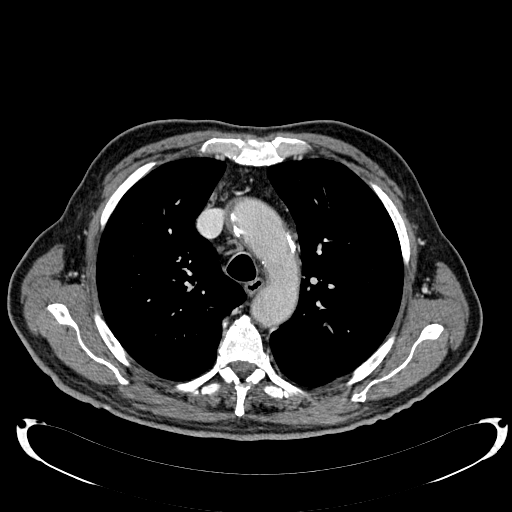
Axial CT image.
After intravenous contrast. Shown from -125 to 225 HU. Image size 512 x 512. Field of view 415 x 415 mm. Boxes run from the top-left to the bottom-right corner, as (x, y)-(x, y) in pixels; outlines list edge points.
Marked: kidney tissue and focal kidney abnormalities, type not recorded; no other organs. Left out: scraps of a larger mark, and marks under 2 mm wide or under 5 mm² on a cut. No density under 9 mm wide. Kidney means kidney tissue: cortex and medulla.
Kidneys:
No kidney is on this slice, which lies about 23 cm above the level of the kidneys.